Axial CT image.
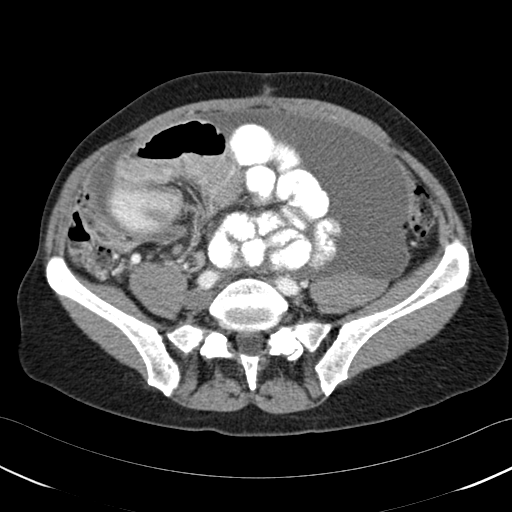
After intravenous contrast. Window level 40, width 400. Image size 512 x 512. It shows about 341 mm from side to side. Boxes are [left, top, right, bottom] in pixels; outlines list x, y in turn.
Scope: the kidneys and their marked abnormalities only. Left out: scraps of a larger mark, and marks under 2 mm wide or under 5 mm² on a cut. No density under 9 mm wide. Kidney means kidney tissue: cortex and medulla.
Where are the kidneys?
This slice is roughly 7 cm below the level of the kidneys and shows no kidney.
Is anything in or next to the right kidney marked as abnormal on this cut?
No.
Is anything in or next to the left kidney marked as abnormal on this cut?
No.